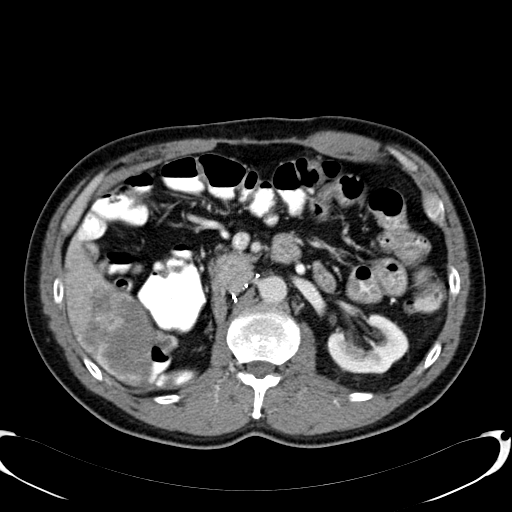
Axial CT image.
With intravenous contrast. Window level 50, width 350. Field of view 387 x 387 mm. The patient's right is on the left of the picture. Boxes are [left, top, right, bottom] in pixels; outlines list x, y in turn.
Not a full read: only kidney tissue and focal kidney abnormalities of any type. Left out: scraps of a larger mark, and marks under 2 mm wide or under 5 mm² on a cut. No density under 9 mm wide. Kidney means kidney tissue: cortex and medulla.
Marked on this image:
There is no right kidney. Left kidney tissue: [326, 313, 410, 375]; the slice crosses its interpolar region.